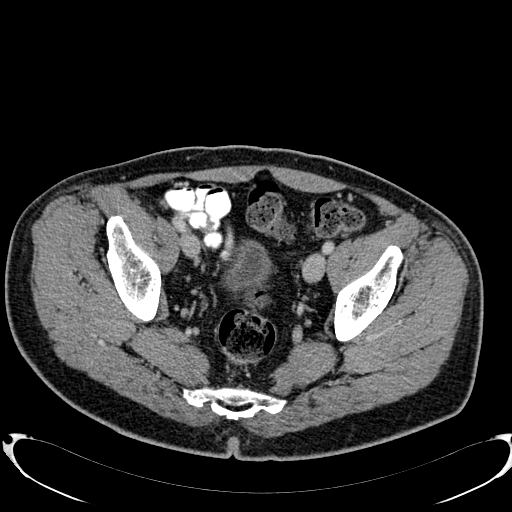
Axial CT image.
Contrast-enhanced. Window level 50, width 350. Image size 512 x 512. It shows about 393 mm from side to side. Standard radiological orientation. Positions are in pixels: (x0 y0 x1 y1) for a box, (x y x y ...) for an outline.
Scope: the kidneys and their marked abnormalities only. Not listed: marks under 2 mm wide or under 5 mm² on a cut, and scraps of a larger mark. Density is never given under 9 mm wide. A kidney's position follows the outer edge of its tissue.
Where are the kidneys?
The slice lies below the level of the kidneys, by about 12 cm; no kidney tissue is cut.
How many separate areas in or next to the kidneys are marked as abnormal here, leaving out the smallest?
None.